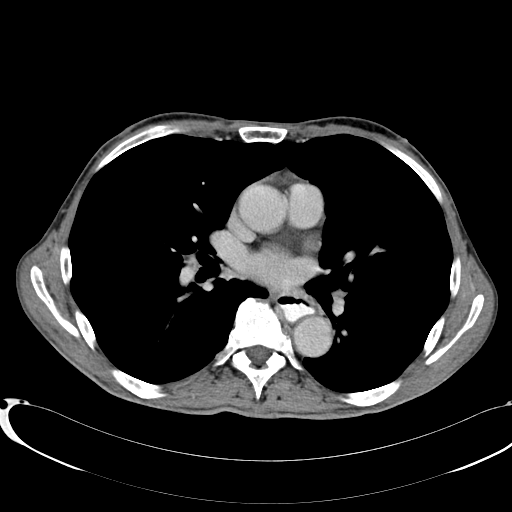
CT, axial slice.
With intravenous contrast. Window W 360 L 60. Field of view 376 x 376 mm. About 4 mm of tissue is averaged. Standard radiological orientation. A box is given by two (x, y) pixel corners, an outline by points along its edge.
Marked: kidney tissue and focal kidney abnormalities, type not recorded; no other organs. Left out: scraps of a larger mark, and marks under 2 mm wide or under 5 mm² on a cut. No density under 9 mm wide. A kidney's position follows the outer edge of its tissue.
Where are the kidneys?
This slice is about 12 cm above the level of the kidneys and shows no kidney.
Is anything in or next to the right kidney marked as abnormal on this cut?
No.
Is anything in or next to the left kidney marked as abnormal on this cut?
No.